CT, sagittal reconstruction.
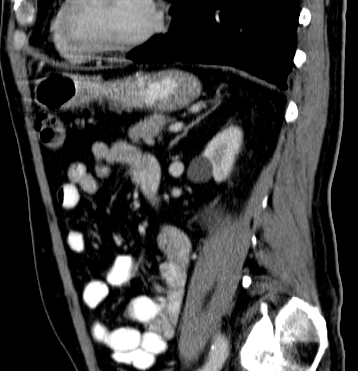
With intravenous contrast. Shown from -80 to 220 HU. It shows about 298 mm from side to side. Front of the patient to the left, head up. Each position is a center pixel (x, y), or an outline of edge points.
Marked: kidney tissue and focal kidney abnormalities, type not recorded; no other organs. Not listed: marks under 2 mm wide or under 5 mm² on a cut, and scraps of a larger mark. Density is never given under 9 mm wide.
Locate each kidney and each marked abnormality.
Left kidney tissue: outline (230, 127) (237, 127) (242, 131) (240, 150) (236, 155) (231, 169) (226, 177) (222, 180) (216, 180) (213, 178) (212, 163) (202, 155) (208, 142) (219, 131).
The left kidney has a focal abnormality of 2.4 x 2.4 cm, anterior part, at center (200, 169); attenuation near 15 HU, close to water in density, darker than the nearby kidney tissue (about 115 HU). The left kidney has a focal abnormality of 2.5 x 2.3 cm, at center (211, 217); separate from the kidney tissue on this cut, joined to it elsewhere; attenuation near 0 HU.
Impression: two marked focal abnormalities on this image.